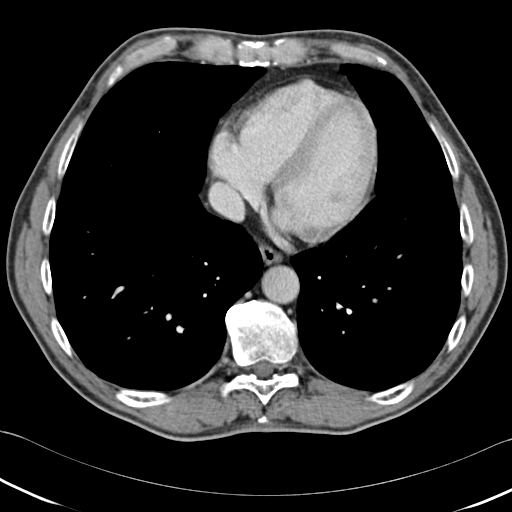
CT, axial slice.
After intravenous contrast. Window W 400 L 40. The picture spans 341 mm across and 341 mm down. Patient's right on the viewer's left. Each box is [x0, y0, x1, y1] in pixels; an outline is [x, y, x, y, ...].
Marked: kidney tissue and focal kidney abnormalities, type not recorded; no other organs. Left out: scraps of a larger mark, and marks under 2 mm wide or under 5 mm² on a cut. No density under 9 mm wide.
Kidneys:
The slice lies above the level of the kidneys, by roughly 6 cm; no kidney tissue is cut.